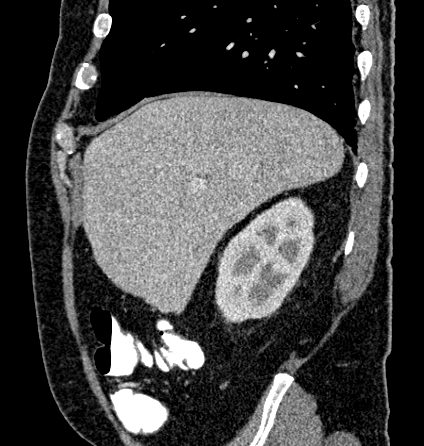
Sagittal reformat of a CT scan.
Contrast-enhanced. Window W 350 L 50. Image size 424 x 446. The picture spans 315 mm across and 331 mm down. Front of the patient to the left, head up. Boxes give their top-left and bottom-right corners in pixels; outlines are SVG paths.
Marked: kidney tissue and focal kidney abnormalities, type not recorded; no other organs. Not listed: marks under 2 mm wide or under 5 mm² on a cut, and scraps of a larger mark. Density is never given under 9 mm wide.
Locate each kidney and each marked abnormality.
Right kidney tissue: x1=215 y1=198 x2=316 y2=323.
No lesion is recorded in the right kidney on this cut.